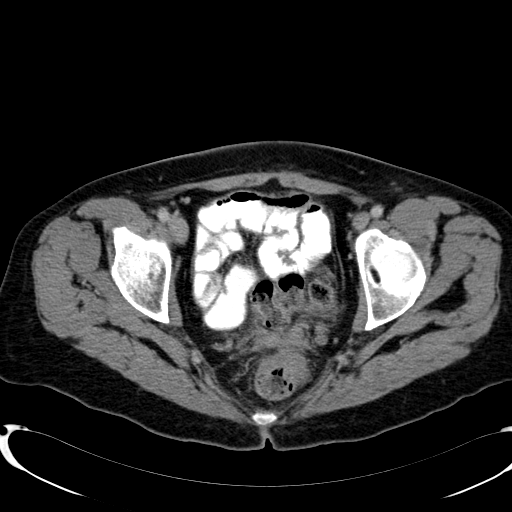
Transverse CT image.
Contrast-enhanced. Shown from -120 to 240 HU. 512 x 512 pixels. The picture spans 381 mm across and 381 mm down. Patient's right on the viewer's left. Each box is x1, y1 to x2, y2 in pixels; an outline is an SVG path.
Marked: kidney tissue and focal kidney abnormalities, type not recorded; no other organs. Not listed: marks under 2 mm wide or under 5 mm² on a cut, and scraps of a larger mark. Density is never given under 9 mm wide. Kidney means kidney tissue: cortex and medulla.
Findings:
This slice is about 13 cm below the level of the kidneys and shows no kidney.